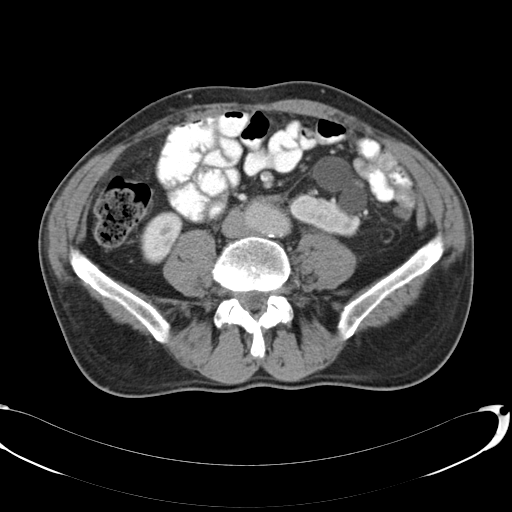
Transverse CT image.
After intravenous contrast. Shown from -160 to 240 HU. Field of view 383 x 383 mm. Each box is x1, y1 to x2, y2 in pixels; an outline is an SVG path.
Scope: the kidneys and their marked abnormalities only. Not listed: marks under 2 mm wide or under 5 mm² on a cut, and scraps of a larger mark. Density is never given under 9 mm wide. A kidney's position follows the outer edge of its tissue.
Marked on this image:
The right renal parenchyma is at x1=140 y1=211 x2=184 y2=265; the slice crosses its lower pole. Left kidney tissue: x1=287 y1=194 x2=361 y2=238; the slice crosses its mid portion.
No focal abnormality is recorded in the left kidney on this cut.